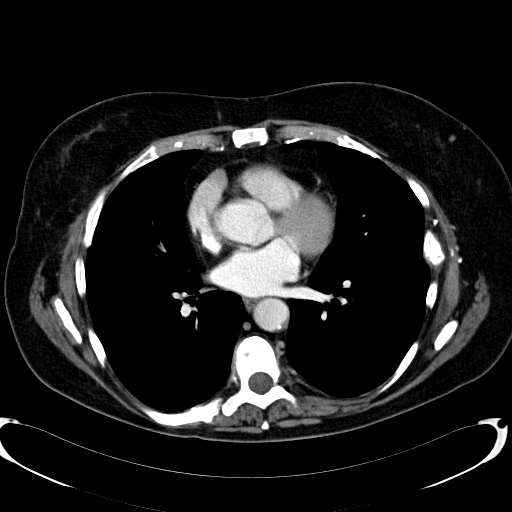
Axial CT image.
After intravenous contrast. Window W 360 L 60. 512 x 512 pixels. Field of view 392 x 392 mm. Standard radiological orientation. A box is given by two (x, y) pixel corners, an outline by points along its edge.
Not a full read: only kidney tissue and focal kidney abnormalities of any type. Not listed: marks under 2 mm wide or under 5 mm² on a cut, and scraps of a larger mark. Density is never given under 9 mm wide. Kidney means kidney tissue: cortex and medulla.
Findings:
The slice lies above the level of the kidneys, by about 13 cm; no kidney tissue is cut.